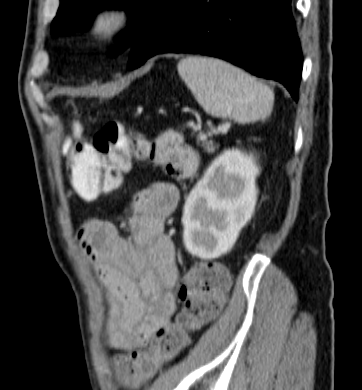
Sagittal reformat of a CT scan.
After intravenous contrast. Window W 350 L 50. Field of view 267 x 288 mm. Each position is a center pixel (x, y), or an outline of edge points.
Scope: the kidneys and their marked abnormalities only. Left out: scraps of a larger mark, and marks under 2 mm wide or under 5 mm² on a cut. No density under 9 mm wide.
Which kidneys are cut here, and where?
Left kidney tissue: outline (234, 148) (255, 155) (257, 163) (260, 167) (260, 172) (256, 181) (256, 210) (252, 219) (242, 230) (233, 248) (228, 253) (214, 260) (193, 256) (187, 251) (183, 242) (182, 216) (187, 196) (214, 159) (225, 150).
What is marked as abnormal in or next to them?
No focal abnormality is marked in the left kidney on this image.